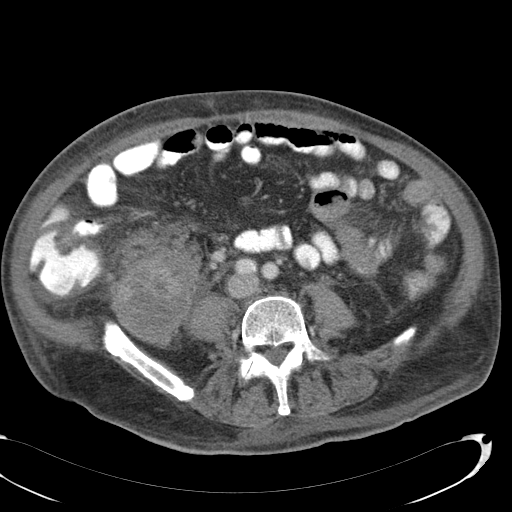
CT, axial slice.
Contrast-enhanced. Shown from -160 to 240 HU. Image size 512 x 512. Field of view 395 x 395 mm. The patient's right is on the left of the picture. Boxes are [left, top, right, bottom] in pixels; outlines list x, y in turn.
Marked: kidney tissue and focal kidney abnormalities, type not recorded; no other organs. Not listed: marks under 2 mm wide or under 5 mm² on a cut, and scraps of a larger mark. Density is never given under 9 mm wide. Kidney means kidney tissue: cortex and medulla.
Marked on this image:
On the right, this cut meets only the focal lesion; it joins the kidney tissue on other slices. No left kidney on this image.
[{"finding": "focal lesion", "kidney": "right", "size": "94 x 69 mm", "density": "mean about 35 HU", "location": "outline [162, 224, 171, 224, 181, 227, 190, 241, 198, 249, 201, 255, 199, 266, 199, 285, 201, 287, 201, 291, 197, 302, 189, 312, 186, 319, 179, 327, 172, 342, 166, 346, 157, 346, 138, 338, 125, 326, 111, 305, 111, 290, 114, 284, 114, 280, 117, 276, 120, 244, 137, 233]"}]